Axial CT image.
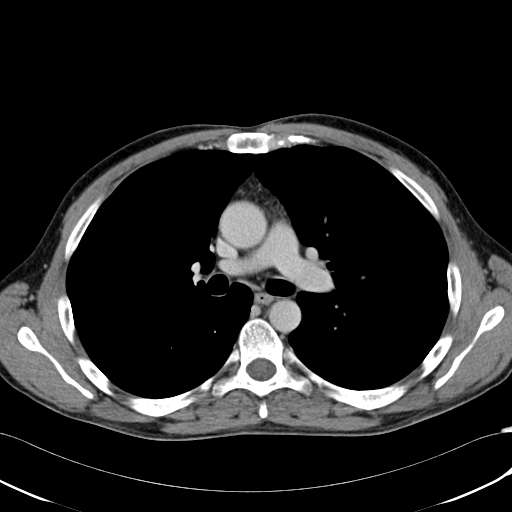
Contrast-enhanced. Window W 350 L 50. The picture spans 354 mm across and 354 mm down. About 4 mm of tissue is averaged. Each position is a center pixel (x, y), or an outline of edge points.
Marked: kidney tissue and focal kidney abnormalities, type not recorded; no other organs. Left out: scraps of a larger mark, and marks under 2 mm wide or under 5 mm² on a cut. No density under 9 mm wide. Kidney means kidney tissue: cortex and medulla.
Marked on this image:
No kidney is on this slice, which lies roughly 18 cm above the level of the kidneys.